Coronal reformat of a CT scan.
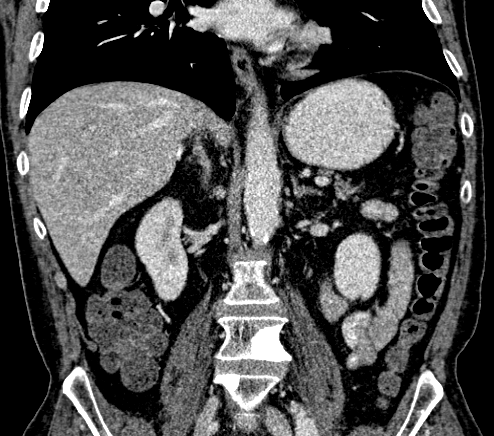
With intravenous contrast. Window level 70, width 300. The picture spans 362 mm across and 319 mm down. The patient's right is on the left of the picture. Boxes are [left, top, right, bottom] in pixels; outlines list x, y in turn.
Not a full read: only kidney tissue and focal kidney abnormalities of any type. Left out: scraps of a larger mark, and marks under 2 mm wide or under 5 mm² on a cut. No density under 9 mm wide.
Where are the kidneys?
Right kidney [133, 196, 190, 302]. Left kidney tissue: [332, 232, 383, 301].
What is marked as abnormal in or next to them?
No focal abnormality is marked in either kidney on this image.